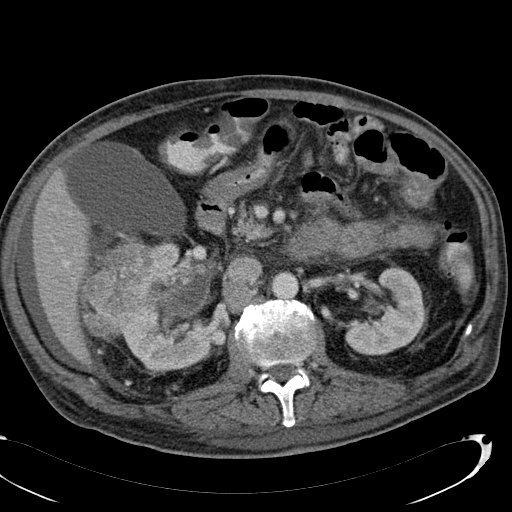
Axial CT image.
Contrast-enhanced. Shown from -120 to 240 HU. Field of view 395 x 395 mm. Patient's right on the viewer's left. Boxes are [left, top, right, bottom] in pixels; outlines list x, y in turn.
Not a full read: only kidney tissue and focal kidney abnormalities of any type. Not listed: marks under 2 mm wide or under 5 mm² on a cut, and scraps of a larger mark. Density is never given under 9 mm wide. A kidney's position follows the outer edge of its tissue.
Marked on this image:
Right kidney tissue: in two parts, outline [155, 295, 160, 299, 157, 330, 162, 335, 164, 340, 166, 342, 178, 342, 192, 332, 195, 331, 204, 333, 211, 344, 211, 352, 207, 357, 188, 368, 182, 368, 177, 370, 152, 370, 148, 369, 132, 353, 127, 344, 126, 337, 124, 335, 127, 321, 132, 317, 138, 315, 142, 311, 143, 307, 146, 305, 148, 298, 151, 297, 154, 299] and outline [164, 243, 173, 244, 178, 248, 178, 259, 176, 260, 174, 264, 170, 280, 167, 283, 163, 283, 158, 286, 158, 284, 156, 283, 157, 280, 156, 262, 150, 253, 145, 250, 146, 247, 145, 245, 156, 246]. Left kidney [344, 266, 427, 357]; the slice crosses its middle third.
- Abnormality of the right kidney, 81 mm, outline [129, 240, 142, 243, 143, 247, 150, 252, 156, 261, 157, 281, 150, 293, 146, 306, 143, 308, 142, 312, 139, 315, 133, 317, 127, 322, 124, 334, 94, 336, 92, 334, 89, 334, 82, 322, 83, 313, 86, 312, 93, 314, 96, 312, 95, 309, 92, 306, 85, 303, 82, 299, 83, 282, 89, 276, 101, 270, 102, 264, 106, 257, 107, 250, 118, 245, 124, 245]; about 75 HU inside, lower than the kidney tissue beside it (about 100 HU).
No focal abnormality is marked in the left kidney on this image.